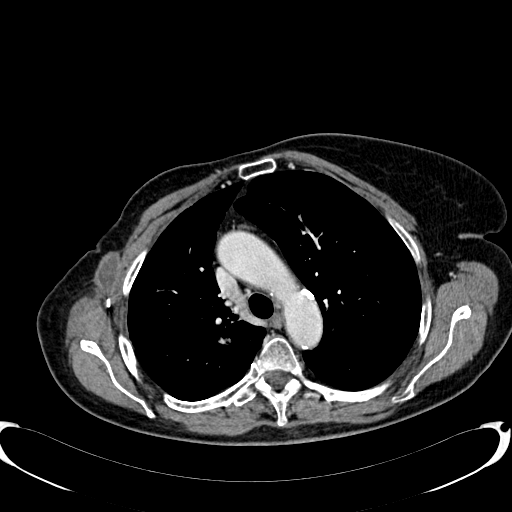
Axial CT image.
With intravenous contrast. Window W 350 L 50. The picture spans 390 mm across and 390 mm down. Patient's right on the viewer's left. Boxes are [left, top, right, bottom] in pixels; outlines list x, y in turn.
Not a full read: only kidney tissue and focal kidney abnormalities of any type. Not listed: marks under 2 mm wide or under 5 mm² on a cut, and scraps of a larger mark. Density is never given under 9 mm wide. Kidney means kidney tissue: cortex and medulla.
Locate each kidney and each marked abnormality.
No kidney is on this slice, which lies roughly 19 cm above the level of the kidney.